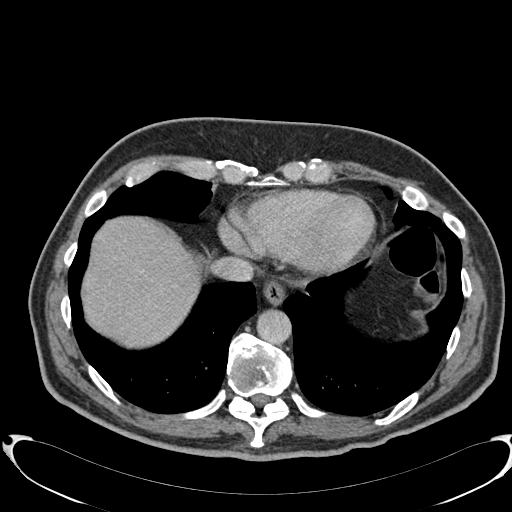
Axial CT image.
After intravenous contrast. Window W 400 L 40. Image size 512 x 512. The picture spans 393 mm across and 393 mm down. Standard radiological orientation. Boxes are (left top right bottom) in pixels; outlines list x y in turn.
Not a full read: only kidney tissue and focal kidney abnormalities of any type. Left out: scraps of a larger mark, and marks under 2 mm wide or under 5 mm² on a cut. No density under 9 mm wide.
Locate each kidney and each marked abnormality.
This slice is roughly 7 cm above the level of the kidneys and shows no kidney.